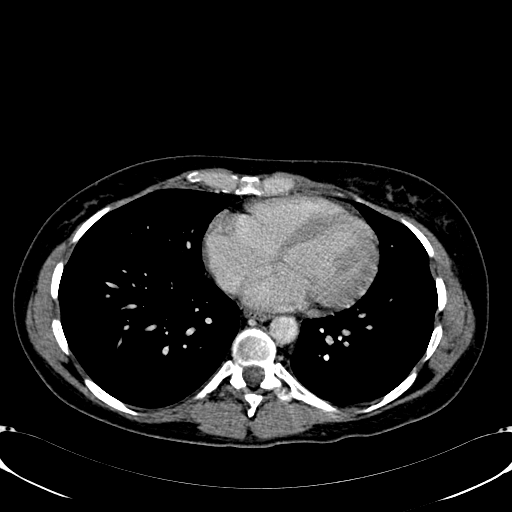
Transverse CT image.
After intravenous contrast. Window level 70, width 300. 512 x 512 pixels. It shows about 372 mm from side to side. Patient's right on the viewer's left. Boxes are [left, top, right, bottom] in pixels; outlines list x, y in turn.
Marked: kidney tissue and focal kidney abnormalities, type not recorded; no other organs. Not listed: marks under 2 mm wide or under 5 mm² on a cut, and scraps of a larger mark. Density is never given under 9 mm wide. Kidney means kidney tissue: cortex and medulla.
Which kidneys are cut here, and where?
No kidney is on this slice, which lies about 6 cm above the level of the kidneys.
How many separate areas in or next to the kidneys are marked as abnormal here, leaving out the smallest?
None.